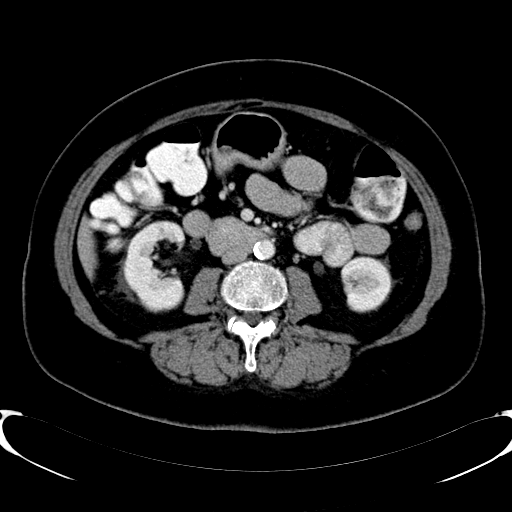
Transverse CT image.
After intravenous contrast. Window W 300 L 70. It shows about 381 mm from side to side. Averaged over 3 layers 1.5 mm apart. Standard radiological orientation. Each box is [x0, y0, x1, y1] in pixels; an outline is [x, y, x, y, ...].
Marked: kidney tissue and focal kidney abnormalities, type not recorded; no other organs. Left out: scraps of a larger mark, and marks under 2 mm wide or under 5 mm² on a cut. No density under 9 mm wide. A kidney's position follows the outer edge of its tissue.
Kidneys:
The right renal parenchyma is at [122, 220, 186, 314]. Left kidney [339, 255, 393, 314], cut through its lower pole.
No lesion is recorded in the left kidney on this cut.